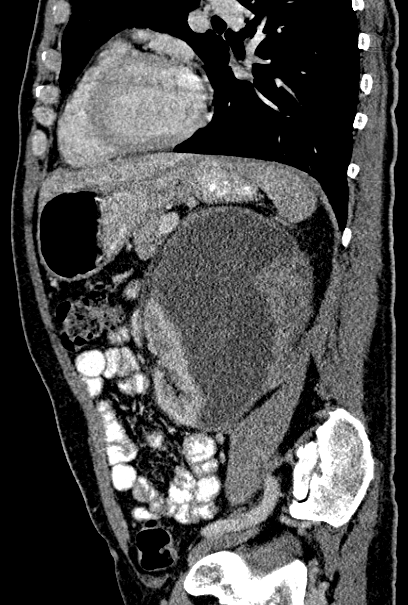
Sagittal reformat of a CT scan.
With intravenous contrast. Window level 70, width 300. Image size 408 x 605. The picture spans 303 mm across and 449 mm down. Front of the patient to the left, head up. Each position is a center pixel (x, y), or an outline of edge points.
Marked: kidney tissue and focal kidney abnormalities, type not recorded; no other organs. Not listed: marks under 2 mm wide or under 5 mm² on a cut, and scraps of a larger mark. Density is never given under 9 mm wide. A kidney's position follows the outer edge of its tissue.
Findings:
Left kidney tissue: in two parts, outline (144, 274) (148, 275) (148, 278) (154, 288) (154, 305) (158, 313) (171, 325) (184, 347) (182, 357) (188, 369) (189, 381) (200, 387) (200, 408) (199, 412) (195, 417) (194, 426) (177, 423) (170, 419) (162, 408) (156, 390) (154, 381) (152, 342) (140, 322) (143, 306) and outline (294, 243) (300, 253) (307, 261) (310, 270) (313, 286) (313, 308) (309, 320) (293, 342) (292, 367) (279, 385) (276, 387) (270, 387) (267, 385) (273, 376) (269, 368) (276, 358) (270, 350) (270, 347) (278, 336) (279, 325) (272, 314) (262, 305) (263, 280) (265, 272) (273, 263) (287, 258) (293, 254).
The left kidney has a focal lesion of 16.7 x 10.8 cm, outline (209, 207) (238, 207) (254, 211) (261, 215) (270, 223) (283, 229) (293, 243) (293, 255) (286, 259) (278, 261) (272, 265) (264, 276) (262, 288) (262, 304) (273, 314) (280, 327) (278, 337) (270, 348) (270, 349) (276, 356) (276, 359) (269, 369) (273, 378) (268, 383) (268, 385) (273, 387) (269, 391) (266, 391) (260, 398) (247, 407) (236, 424) (223, 429) (216, 430) (203, 430) (194, 425) (195, 415) (199, 411) (200, 407) (200, 397) (198, 390) (200, 388) (189, 382) (188, 371) (182, 358) (184, 348) (170, 325) (158, 314) (154, 307) (154, 290) (146, 273) (156, 258) (169, 244) (174, 229) (185, 220) (204, 211); mean about 20 HU, lower than the kidney tissue beside it (about 70 HU).